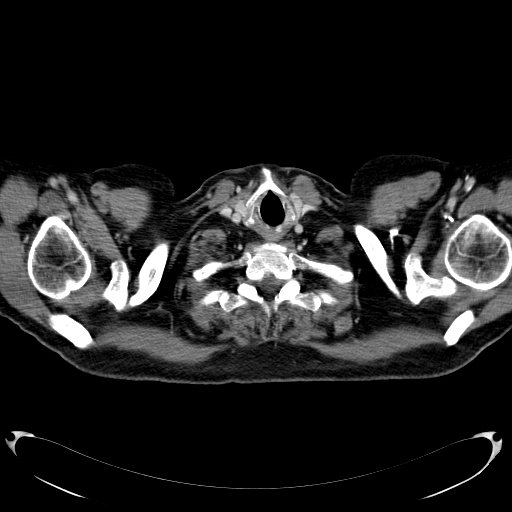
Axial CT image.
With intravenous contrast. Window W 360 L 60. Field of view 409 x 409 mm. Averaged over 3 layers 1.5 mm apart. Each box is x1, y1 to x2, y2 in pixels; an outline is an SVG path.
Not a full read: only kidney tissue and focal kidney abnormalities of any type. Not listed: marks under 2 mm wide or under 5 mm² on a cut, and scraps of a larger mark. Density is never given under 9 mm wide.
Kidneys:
The slice lies above the level of the kidneys, by about 26 cm; no kidney tissue is cut.